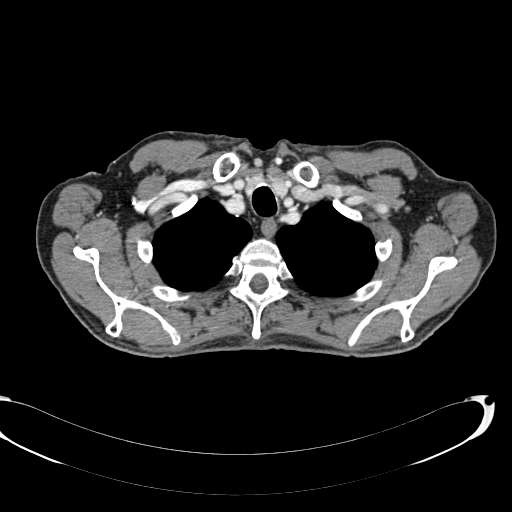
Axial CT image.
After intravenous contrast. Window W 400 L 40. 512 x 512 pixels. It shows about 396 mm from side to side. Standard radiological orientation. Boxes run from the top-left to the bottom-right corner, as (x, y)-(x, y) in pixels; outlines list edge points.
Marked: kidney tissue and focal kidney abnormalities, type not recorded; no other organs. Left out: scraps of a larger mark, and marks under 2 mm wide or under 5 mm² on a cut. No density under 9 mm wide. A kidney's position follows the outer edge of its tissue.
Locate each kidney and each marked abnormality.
The slice lies above the level of the kidney, by about 24 cm; no kidney tissue is cut.